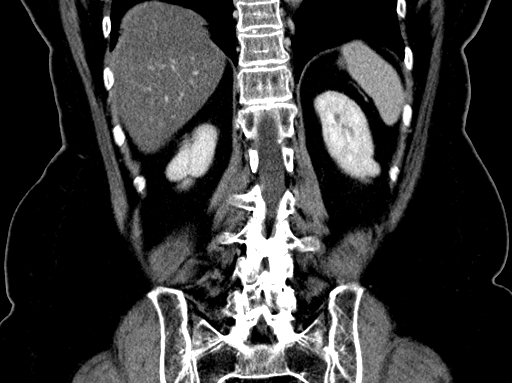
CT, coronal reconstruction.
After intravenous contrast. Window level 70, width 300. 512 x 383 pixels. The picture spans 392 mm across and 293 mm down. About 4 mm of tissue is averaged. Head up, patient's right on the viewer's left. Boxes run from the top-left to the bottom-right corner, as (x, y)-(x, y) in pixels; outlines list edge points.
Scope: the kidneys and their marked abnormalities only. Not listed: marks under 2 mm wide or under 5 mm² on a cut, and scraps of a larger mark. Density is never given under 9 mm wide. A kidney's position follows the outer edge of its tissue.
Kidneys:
The right renal parenchyma is at (165, 123)-(219, 189). The left renal parenchyma is at (313, 89)-(380, 180).
No focal abnormality is marked in either kidney on this image.